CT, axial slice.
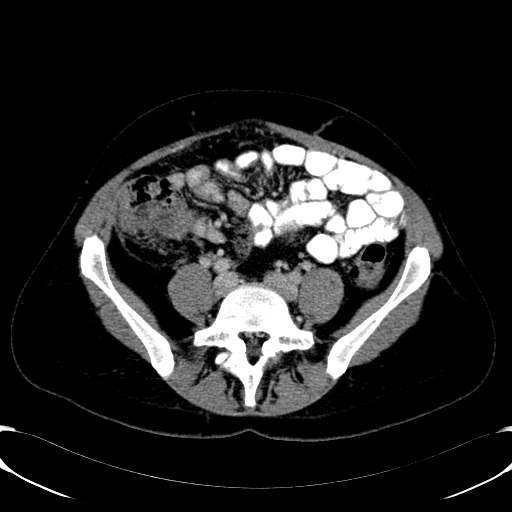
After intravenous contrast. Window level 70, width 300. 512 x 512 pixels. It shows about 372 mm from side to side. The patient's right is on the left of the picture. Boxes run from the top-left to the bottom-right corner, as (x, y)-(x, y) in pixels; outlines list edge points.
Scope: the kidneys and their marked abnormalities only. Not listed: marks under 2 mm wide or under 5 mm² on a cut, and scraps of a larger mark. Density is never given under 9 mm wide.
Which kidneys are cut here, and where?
The slice lies below the level of the kidneys, by about 3 cm; no kidney tissue is cut.
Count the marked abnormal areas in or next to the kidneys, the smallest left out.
None.